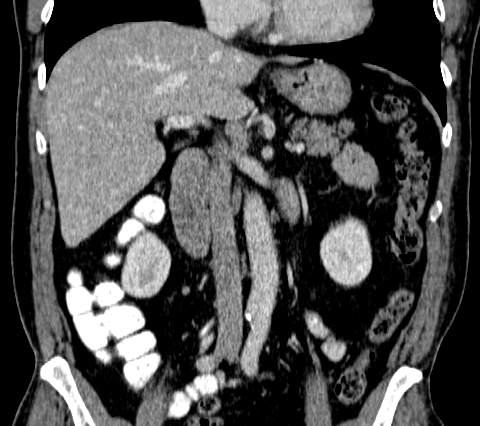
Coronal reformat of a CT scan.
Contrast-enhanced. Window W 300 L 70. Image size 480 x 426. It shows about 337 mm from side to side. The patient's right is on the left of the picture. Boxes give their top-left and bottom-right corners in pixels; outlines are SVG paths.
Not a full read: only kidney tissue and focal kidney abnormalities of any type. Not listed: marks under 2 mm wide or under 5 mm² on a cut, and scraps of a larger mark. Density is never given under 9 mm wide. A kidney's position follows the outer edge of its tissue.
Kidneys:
Right kidney tissue: outline M147 235H154L161 240L163 244H165L169 250L171 265L169 267L168 278L163 284L162 289L156 295L148 299H138L136 297L129 295L123 288L122 274L125 268L128 253L133 244Z. Left kidney tissue: outline M347 218H355L366 227L367 234L369 236L370 247L372 249V267L370 269V272L366 278L355 287H344L338 282H336L327 273L323 265L322 258L320 256V244L325 238L327 232L332 227H335L340 223L344 222Z.
No focal lesion is recorded in either kidney on this cut.